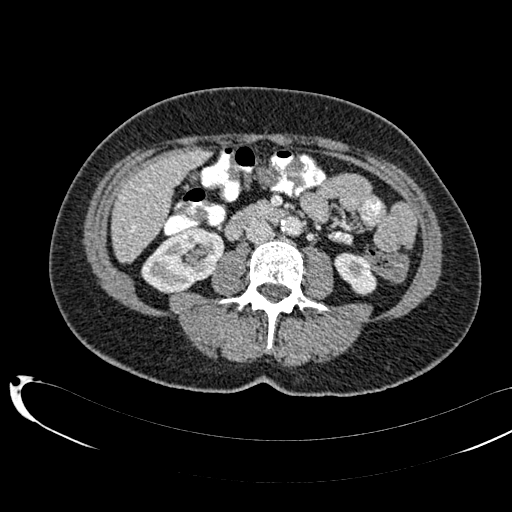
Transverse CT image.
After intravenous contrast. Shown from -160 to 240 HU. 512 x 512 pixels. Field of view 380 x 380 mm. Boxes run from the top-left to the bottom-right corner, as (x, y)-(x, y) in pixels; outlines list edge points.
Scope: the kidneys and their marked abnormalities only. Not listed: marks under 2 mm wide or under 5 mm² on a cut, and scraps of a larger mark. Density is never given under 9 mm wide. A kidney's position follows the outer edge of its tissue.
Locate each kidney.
The right renal parenchyma is at (140, 226)-(225, 294), at the level of its lower pole. Left kidney tissue: (334, 253)-(379, 295); the slice crosses its lower pole.
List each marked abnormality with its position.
No focal abnormality is marked in either kidney on this image.